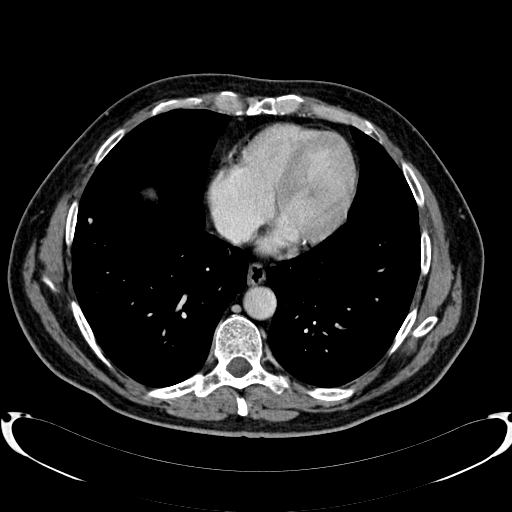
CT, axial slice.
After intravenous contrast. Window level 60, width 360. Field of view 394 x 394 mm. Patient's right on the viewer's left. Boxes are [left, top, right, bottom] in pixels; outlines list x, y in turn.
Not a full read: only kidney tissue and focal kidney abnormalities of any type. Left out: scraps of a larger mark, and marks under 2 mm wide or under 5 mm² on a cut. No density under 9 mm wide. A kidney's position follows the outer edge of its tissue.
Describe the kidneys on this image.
The slice lies above the level of the kidneys, by about 8 cm; no kidney tissue is cut.